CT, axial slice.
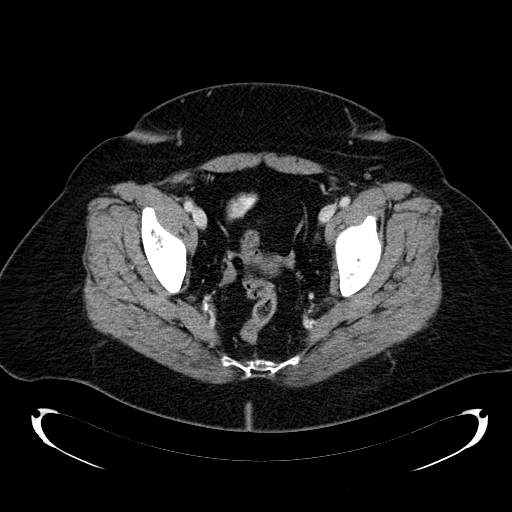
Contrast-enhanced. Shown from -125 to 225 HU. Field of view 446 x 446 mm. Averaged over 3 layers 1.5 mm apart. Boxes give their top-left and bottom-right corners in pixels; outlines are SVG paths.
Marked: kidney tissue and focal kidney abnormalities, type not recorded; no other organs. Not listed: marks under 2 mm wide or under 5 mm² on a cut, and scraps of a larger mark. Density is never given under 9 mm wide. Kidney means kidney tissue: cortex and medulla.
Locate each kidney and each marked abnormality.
This slice is about 12 cm below the level of the kidneys and shows no kidney.